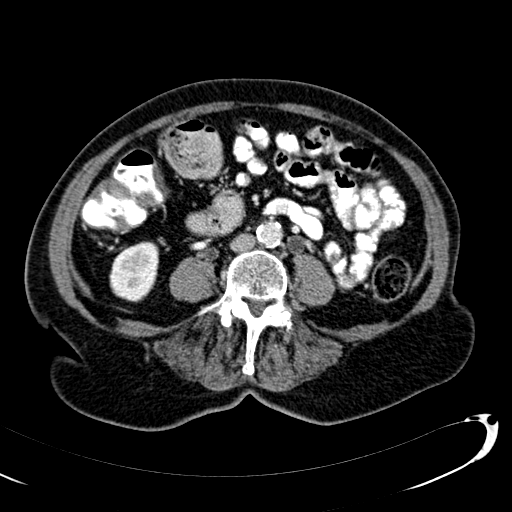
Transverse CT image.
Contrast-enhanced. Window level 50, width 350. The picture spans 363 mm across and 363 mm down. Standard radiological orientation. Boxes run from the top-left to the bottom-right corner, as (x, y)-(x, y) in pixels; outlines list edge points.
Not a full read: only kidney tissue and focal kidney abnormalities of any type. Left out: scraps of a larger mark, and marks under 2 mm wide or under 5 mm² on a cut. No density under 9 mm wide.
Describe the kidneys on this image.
Right kidney tissue: outline (144, 241) (151, 241) (158, 247) (159, 261) (157, 278) (155, 279) (155, 284) (152, 287) (151, 292) (144, 299) (133, 302) (132, 300) (120, 298) (114, 293) (113, 289) (111, 288) (110, 281) (111, 269) (113, 268) (114, 261) (121, 252) (126, 250) (127, 248) (132, 247) (133, 245) (143, 243), at the level of its lower third. No left kidney on this image.
No abnormality is recorded in the right kidney on this cut.